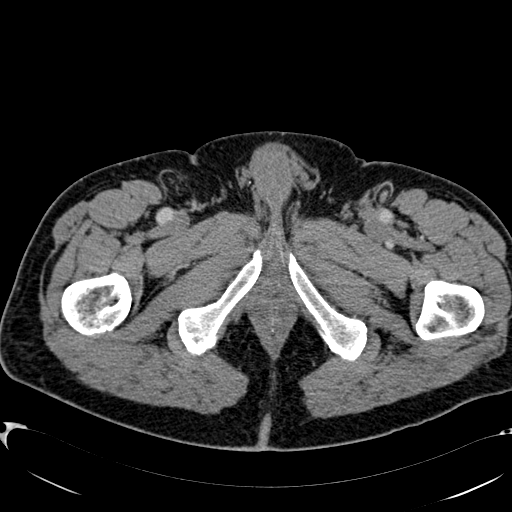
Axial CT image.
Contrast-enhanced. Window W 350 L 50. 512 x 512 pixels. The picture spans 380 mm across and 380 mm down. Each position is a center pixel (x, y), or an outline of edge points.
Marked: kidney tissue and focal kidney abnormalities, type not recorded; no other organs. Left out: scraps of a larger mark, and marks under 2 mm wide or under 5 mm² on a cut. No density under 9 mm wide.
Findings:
No kidney is on this slice, which lies roughly 24 cm below the level of the kidney.